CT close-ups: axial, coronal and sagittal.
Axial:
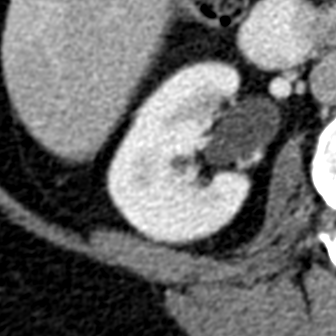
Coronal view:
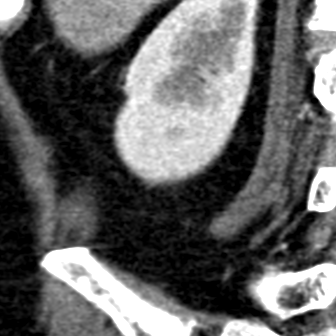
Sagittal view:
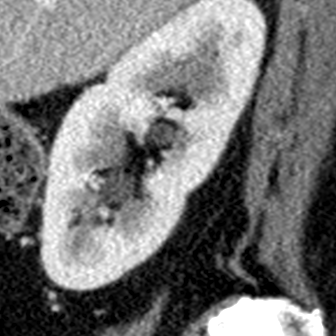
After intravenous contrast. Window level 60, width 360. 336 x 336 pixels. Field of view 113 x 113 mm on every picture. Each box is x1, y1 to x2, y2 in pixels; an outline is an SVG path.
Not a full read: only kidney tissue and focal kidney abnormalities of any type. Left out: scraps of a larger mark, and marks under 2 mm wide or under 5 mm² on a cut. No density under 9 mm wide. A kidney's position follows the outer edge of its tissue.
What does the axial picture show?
Right kidney tissue: outline M199 65H226L230 67L237 73L238 87L237 89H233L224 101L209 115L196 137V142L187 152L175 154L171 158V167L179 177L195 188H205L225 172L240 173L248 178L246 191L242 203L235 213L223 225L219 226L203 238L195 241H165L162 239H151L134 226L124 214L123 209L117 203L115 196L110 191V174L114 168V162L124 141L135 129L152 97L174 75Z, at the level of its mid portion.
The right kidney shows no marked lesion here.
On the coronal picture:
Right kidney tissue: outline M187 0H256L252 74L241 101L238 110V118L233 129L220 146L218 153L205 168L193 174L148 176L140 173L129 165L121 138L117 132L126 106V81L144 44L174 10Z.
No focal abnormality is marked in the right kidney on this image.
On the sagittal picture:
Right kidney tissue: outline M203 0H243L249 2L262 14L266 23V38L261 53L259 74L240 119L229 138L225 151L217 166L191 193L172 227L152 254L109 282L88 292H74L65 288L48 277L41 254L45 189L49 174L50 160L56 149L60 129L77 103L96 87L105 83L110 71L135 44L146 36L167 26Z.
No focal abnormality is marked in the right kidney on this image.